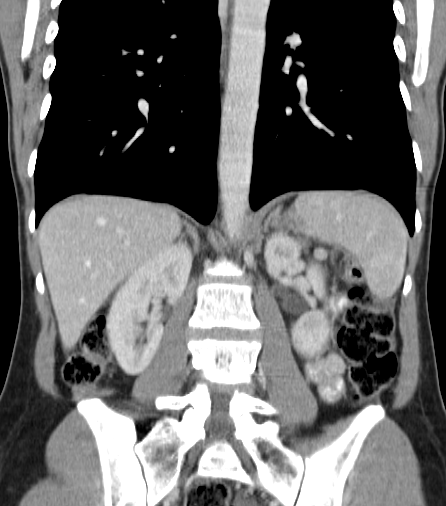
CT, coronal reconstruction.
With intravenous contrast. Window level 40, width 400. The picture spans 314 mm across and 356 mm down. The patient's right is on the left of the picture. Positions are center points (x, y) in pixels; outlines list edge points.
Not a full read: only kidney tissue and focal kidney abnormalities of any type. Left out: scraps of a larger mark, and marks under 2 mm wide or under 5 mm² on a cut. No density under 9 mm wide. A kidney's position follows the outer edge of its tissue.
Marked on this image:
Right kidney tissue: outline (174, 244) (185, 244) (188, 247) (188, 250) (191, 254) (191, 268) (189, 277) (185, 284) (183, 292) (180, 294) (167, 296) (162, 292) (156, 292) (152, 296) (152, 299) (148, 305) (148, 315) (142, 321) (140, 325) (143, 331) (146, 326) (150, 323) (157, 322) (162, 324) (162, 337) (158, 349) (156, 351) (155, 358) (152, 360) (152, 362) (145, 371) (143, 371) (140, 375) (129, 375) (120, 366) (111, 347) (111, 334) (108, 328) (108, 316) (112, 301) (117, 291) (138, 268) (159, 252) (171, 247). Left kidney tissue: in three parts, outline (275, 233) (284, 233) (286, 235) (290, 235) (297, 240) (300, 247) (299, 262) (290, 265) (284, 272) (277, 276) (272, 275) (268, 271) (265, 259) (265, 249) (267, 241) (270, 236), outline (314, 308) (323, 310) (330, 321) (333, 330) (331, 334) (331, 339) (326, 349) (316, 358) (302, 358) (295, 347) (296, 345) (293, 341) (291, 329) (301, 314) (310, 311) and outline (310, 266) (317, 266) (322, 269) (323, 271) (326, 287) (326, 295) (322, 299) (318, 299) (316, 297) (312, 288) (306, 281) (306, 270).